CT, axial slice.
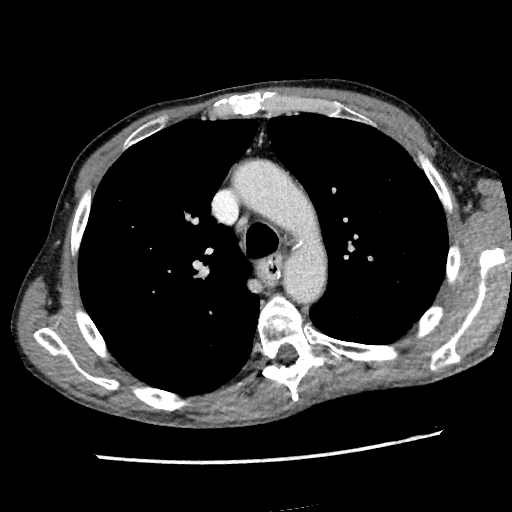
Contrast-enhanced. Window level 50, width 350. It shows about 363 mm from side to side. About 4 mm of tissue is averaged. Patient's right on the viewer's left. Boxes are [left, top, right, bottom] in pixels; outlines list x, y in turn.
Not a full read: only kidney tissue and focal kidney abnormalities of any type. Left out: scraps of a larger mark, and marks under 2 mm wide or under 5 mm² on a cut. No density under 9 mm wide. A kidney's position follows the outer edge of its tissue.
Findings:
No kidney is on this slice, which lies about 14 cm above the level of the kidneys.